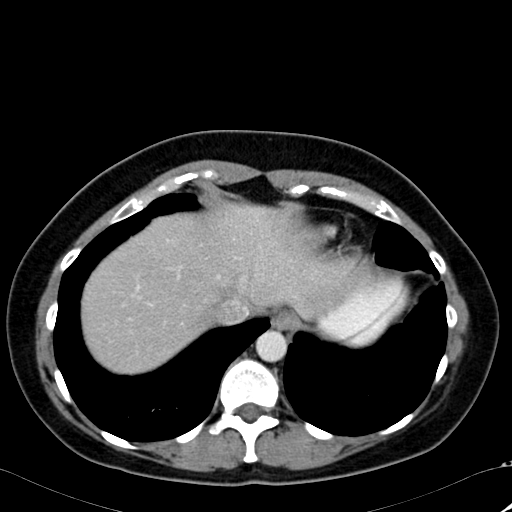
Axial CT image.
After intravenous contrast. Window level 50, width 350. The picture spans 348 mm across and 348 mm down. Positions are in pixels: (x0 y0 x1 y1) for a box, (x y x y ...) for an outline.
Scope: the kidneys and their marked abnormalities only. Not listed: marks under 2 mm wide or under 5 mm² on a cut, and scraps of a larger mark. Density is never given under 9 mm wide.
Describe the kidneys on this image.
No kidney is on this slice, which lies roughly 3 cm above the level of the kidneys.